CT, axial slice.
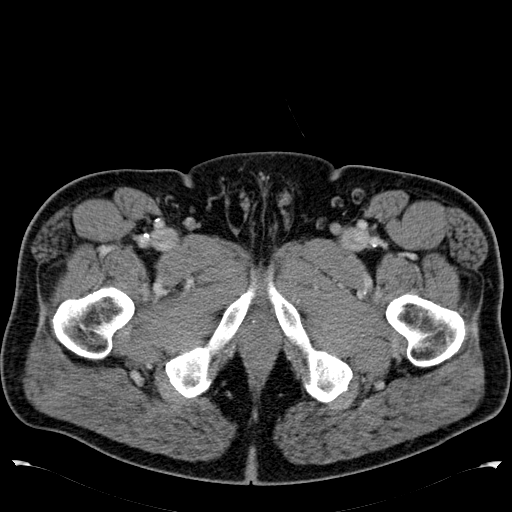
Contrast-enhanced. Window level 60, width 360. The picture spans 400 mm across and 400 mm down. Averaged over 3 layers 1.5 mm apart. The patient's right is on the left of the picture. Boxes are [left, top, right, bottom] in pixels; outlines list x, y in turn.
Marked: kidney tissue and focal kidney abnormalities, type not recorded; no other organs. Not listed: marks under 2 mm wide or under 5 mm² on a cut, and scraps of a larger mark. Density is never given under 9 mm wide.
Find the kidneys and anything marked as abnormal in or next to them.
The slice lies below the level of the kidneys, by roughly 22 cm; no kidney tissue is cut.